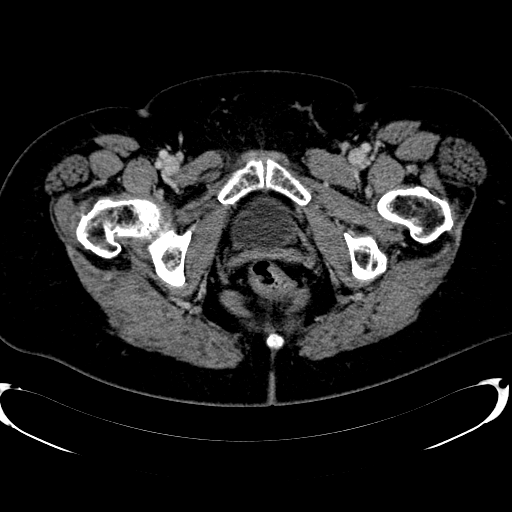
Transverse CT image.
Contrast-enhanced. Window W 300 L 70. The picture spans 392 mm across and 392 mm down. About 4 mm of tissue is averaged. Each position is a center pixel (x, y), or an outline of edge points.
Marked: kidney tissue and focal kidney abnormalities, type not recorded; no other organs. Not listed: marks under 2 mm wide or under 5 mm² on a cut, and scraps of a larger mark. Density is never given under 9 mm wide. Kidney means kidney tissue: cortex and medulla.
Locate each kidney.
No kidney is on this slice, which lies about 18 cm below the level of the kidneys.
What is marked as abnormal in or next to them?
None.